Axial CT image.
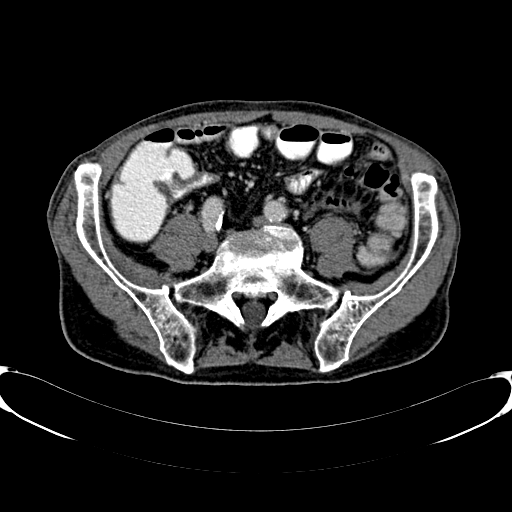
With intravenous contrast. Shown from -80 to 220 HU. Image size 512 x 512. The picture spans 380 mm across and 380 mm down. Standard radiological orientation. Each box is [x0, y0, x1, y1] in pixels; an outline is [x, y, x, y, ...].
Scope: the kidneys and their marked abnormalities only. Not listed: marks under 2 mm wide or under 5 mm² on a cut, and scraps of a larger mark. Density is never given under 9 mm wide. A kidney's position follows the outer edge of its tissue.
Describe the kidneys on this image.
The slice lies below the level of the kidneys, by roughly 9 cm; no kidney tissue is cut.